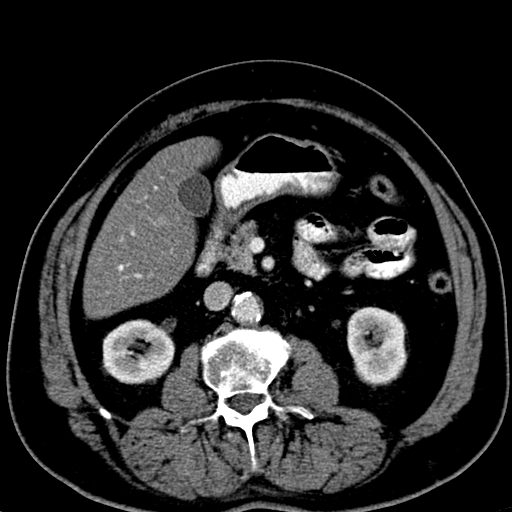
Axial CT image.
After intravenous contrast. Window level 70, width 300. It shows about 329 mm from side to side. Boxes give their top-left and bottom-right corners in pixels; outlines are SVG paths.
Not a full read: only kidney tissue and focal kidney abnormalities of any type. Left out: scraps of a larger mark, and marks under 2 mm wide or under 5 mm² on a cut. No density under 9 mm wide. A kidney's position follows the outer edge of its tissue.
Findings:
The right renal parenchyma is at x1=101 y1=318 x2=176 y2=385, cut through its lower pole. Left kidney tissue: x1=345 y1=305 x2=408 y2=387; the slice crosses its lower pole.
No focal abnormality is marked in the left kidney on this image.